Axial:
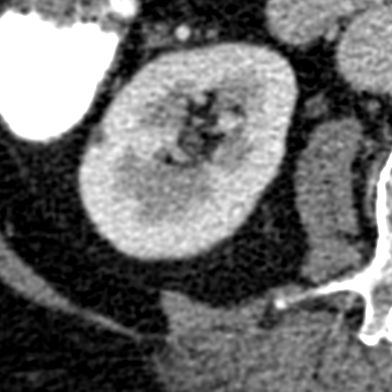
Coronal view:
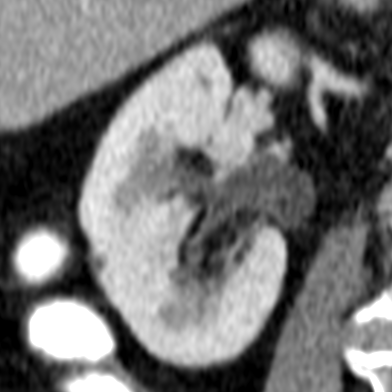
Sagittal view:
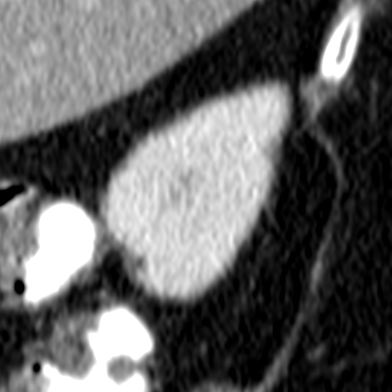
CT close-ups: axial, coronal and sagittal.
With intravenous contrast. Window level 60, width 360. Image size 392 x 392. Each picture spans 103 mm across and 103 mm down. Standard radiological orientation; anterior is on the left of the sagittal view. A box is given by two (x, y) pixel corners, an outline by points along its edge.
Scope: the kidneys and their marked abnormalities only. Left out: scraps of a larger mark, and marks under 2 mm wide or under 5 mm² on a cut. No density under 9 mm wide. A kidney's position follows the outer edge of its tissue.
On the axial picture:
Right kidney tissue: outline (219, 44) (267, 47) (272, 55) (284, 59) (285, 65) (294, 72) (297, 100) (291, 110) (291, 121) (285, 125) (285, 142) (282, 145) (279, 165) (271, 173) (270, 180) (262, 185) (262, 191) (256, 197) (253, 211) (248, 214) (244, 223) (234, 230) (229, 238) (221, 244) (214, 245) (206, 253) (197, 253) (194, 256) (154, 256) (151, 261) (146, 261) (143, 256) (123, 253) (118, 245) (103, 238) (99, 229) (91, 223) (85, 206) (85, 196) (79, 191) (79, 167) (85, 162) (88, 146) (101, 146) (105, 143) (108, 136) (100, 125) (102, 118) (108, 114) (114, 97) (118, 96) (126, 85) (130, 84) (137, 77) (137, 74) (148, 66) (149, 62) (164, 56) (179, 55) (181, 50) (198, 50) (202, 47) (216, 47).
6 x 6 mm lesion of the right kidney, lateral part, at (84, 121)-(110, 148).
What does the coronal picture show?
Right kidney tissue: in two parts, outline (201, 44) (214, 45) (221, 52) (222, 60) (230, 74) (230, 106) (226, 112) (227, 128) (220, 132) (206, 148) (197, 153) (184, 154) (181, 157) (180, 191) (184, 201) (186, 225) (175, 248) (176, 257) (186, 277) (203, 280) (213, 279) (218, 275) (235, 245) (256, 228) (274, 227) (279, 229) (282, 235) (285, 246) (285, 268) (280, 293) (252, 343) (237, 358) (210, 371) (183, 371) (167, 361) (159, 359) (141, 345) (139, 339) (102, 289) (99, 276) (106, 265) (106, 259) (95, 256) (91, 252) (84, 225) (79, 220) (79, 198) (84, 190) (85, 179) (98, 152) (104, 132) (119, 115) (120, 110) (137, 88) (151, 74) (158, 72) (166, 63) (174, 60) (183, 51) and (250, 31)-(299, 87).
Lesion of the right kidney, lateral lower third, 5 x 5 mm, at (87, 254)-(109, 275).
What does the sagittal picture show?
Right kidney tissue: outline (266, 87) (275, 87) (285, 100) (284, 128) (274, 144) (273, 164) (265, 195) (249, 231) (243, 236) (223, 272) (202, 289) (184, 293) (147, 289) (140, 277) (145, 265) (145, 259) (129, 254) (127, 248) (112, 233) (108, 224) (106, 198) (112, 179) (130, 157) (160, 131) (190, 117) (196, 110) (214, 102) (233, 96) (250, 94).
The right kidney has a lesion of 5 x 5 mm, anterior lower third, at (123, 254)-(147, 275).
The lesion at (84, 121)-(110, 148) (axial), (87, 254)-(109, 275) (coronal) and (123, 254)-(147, 275) (sagittal) is one and the same: right kidney, lateral lower third, transverse 6 mm, AP 6 mm, craniocaudal 4 mm.